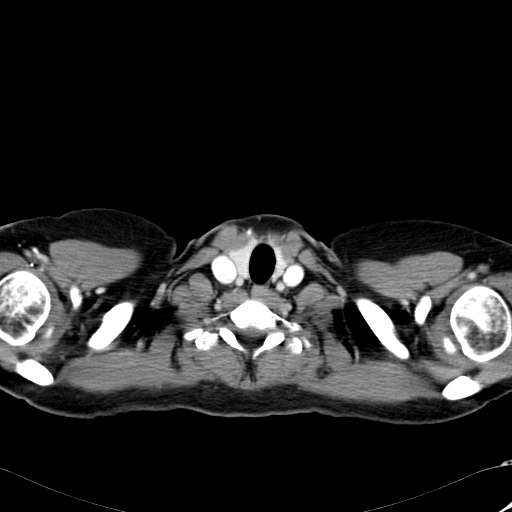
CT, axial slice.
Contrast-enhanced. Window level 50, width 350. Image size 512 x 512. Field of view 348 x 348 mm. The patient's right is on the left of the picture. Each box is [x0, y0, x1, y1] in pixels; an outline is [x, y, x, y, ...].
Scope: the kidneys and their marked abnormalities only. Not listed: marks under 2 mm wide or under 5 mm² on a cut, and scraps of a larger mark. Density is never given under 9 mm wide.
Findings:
No kidney is on this slice, which lies roughly 27 cm above the level of the kidneys.